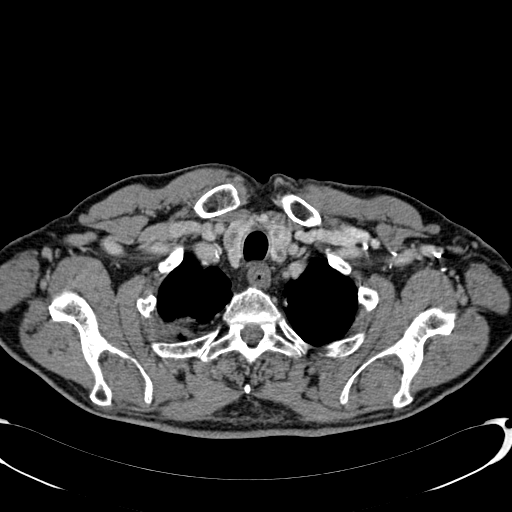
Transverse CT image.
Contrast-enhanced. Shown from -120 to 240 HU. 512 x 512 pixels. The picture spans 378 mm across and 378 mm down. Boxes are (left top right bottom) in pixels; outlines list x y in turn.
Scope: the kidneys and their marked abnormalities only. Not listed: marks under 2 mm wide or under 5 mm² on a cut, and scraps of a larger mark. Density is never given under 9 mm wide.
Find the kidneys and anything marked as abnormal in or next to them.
This slice is roughly 29 cm above the level of the kidneys and shows no kidney.